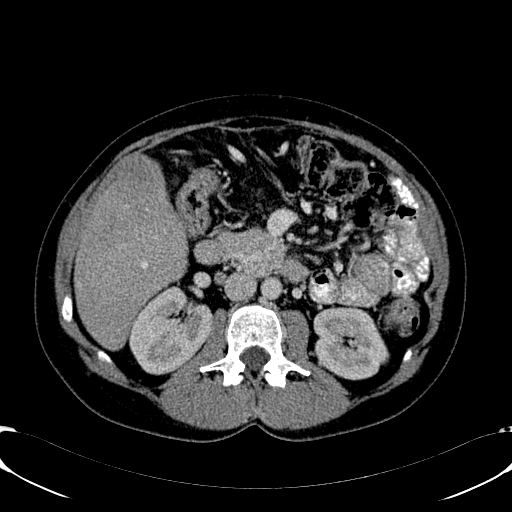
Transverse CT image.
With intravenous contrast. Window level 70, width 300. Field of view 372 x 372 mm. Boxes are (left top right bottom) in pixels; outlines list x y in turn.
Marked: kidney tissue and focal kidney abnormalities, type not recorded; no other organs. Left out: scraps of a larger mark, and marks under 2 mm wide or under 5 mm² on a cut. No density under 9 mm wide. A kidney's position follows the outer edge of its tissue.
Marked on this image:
Right kidney tissue: (127 285 216 378), at the level of its mid portion. Left kidney tissue: (312 306 392 381), cut through its lower pole.
No lesion is recorded in either kidney on this cut.